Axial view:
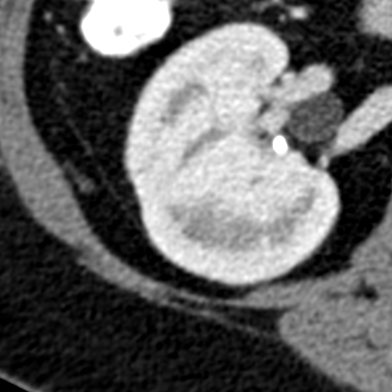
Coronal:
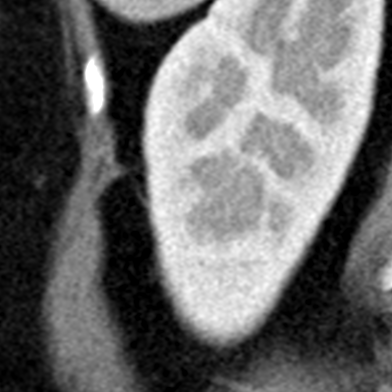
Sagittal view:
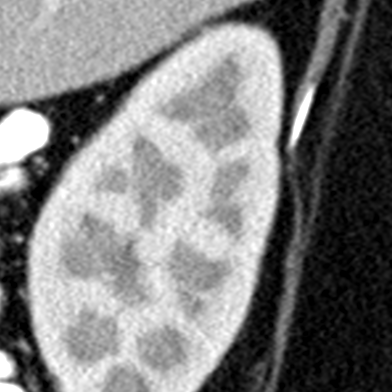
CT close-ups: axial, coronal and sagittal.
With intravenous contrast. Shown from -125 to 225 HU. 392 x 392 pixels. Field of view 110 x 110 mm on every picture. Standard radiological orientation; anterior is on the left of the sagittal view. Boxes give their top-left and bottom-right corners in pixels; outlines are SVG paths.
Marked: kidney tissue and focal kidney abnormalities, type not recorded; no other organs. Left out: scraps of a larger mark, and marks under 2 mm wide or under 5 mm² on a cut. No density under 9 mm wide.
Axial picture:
The right renal parenchyma is at x1=124 y1=18 x2=344 y2=288, cut through its mid portion.
No focal abnormality is recorded in the right kidney on this cut.
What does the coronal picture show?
Right kidney tissue: x1=138 y1=0 x2=391 y2=348 (partly outside the picture).
The right kidney shows no marked focal abnormality here.
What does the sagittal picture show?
The right renal parenchyma is at x1=23 y1=19 x2=289 y2=391.
The right kidney shows no marked focal abnormality here.